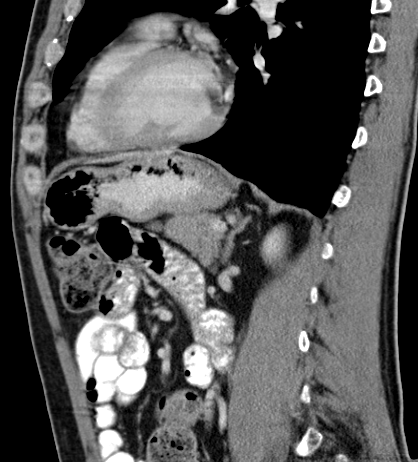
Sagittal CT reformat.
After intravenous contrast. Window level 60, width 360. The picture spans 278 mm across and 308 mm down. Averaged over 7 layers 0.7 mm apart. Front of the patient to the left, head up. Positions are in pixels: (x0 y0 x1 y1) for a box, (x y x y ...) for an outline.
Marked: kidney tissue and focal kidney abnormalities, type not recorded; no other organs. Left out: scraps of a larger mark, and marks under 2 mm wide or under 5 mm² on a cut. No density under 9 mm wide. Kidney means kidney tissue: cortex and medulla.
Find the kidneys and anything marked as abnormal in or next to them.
The left renal parenchyma is at (260 224 289 268).
No focal abnormality is marked in the left kidney on this image.